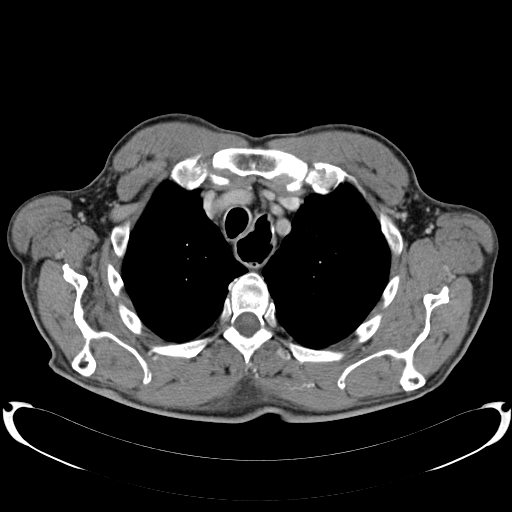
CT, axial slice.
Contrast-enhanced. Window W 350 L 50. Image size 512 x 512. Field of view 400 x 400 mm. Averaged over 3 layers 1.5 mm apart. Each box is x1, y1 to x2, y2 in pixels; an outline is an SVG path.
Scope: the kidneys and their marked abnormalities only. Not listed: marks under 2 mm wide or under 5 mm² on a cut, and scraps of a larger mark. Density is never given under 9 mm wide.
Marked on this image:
The slice lies above the level of the kidneys, by about 17 cm; no kidney tissue is cut.